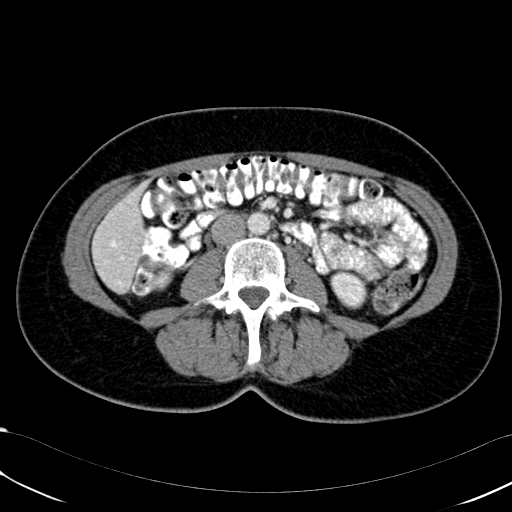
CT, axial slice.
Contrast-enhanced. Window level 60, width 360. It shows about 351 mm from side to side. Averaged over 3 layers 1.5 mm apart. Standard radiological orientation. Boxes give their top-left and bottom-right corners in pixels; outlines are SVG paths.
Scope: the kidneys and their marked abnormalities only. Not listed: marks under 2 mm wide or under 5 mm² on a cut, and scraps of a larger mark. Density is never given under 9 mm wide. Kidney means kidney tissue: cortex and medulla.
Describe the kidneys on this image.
Right kidney x1=151 y1=269 x2=173 y2=291, cut through its lower pole. Left kidney tissue: x1=329 y1=271 x2=368 y2=310; the slice crosses its lower pole.
No focal abnormality is marked in either kidney on this image.